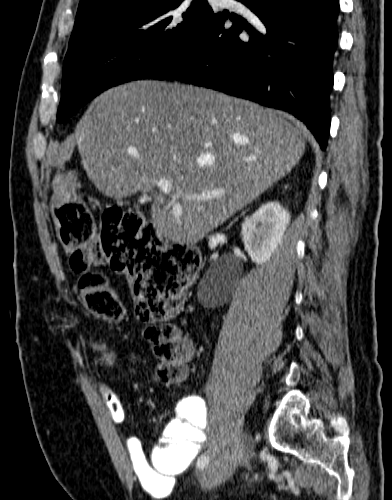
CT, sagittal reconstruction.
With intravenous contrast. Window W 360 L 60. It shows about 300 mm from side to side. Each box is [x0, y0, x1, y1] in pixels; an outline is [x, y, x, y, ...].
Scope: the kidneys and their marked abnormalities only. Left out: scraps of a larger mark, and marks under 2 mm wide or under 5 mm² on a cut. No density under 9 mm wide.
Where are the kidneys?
The right renal parenchyma is at [239, 198, 293, 268].
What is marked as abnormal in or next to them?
The right kidney shows no marked lesion here.